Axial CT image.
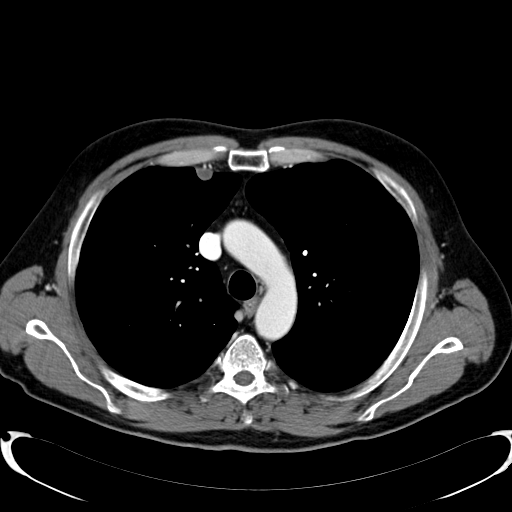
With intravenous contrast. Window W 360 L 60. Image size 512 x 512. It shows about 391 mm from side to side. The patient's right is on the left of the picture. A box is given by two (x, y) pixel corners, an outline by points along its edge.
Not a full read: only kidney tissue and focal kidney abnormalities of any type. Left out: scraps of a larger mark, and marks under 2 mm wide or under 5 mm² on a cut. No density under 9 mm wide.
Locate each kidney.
This slice is roughly 22 cm above the level of the kidney and shows no kidney.
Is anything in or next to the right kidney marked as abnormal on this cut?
No.
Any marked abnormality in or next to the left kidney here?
No.